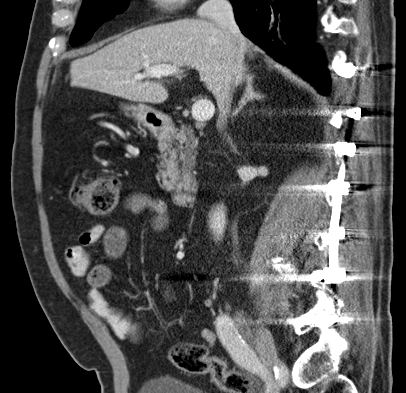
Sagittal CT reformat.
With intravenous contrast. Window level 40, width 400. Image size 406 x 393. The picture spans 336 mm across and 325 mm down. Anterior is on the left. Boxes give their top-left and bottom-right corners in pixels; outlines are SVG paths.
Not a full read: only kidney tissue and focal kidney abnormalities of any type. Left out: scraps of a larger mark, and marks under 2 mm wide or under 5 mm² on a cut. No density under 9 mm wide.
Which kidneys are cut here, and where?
Right kidney tissue: x1=209 y1=205 x2=228 y2=236.
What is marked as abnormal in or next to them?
No focal abnormality is recorded in the right kidney on this cut.